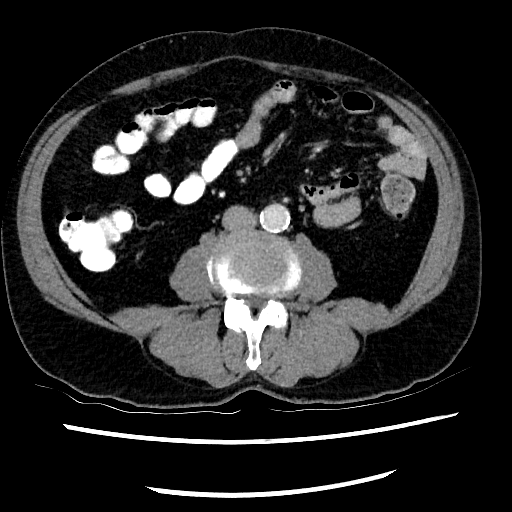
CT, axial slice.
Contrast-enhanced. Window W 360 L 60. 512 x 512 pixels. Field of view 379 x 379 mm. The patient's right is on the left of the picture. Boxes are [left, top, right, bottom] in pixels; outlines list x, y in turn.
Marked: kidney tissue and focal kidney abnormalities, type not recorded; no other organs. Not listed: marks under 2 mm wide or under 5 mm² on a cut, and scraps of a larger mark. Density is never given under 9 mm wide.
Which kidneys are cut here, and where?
This slice is less than 3 cm below the level of the kidneys and shows no kidney.
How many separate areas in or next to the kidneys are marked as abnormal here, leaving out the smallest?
None.